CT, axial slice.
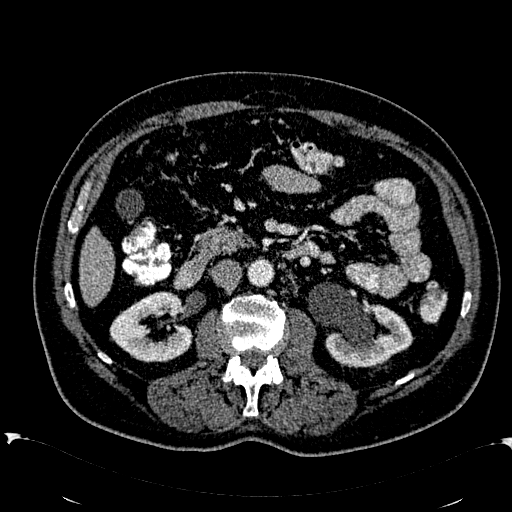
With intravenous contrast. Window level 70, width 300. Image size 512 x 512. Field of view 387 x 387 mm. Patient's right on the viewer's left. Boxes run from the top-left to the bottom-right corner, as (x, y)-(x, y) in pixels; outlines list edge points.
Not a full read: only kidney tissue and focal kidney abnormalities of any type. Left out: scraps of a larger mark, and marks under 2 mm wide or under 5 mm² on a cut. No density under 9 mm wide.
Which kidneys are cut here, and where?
Right kidney tissue: outline (157, 292) (168, 292) (173, 294) (179, 298) (181, 307) (178, 309) (161, 309) (156, 315) (149, 316) (147, 319) (142, 321) (139, 324) (149, 329) (148, 337) (150, 339) (157, 341) (164, 341) (173, 334) (177, 330) (177, 327) (179, 326) (189, 327) (192, 337) (190, 346) (186, 352) (178, 357) (167, 361) (146, 362) (136, 358) (121, 348) (113, 340) (110, 328) (114, 320) (133, 304) (148, 295). Left kidney tissue: outline (374, 304) (380, 304) (381, 306) (389, 308) (391, 311) (396, 312) (399, 316) (401, 316) (410, 329) (411, 335) (413, 336) (413, 343) (405, 351) (398, 353) (397, 355) (391, 357) (388, 361) (380, 365) (349, 366) (340, 364) (338, 361) (336, 361) (329, 355) (328, 350) (325, 347) (328, 336) (332, 333) (337, 333) (338, 335) (343, 336) (346, 341) (348, 341) (350, 344) (355, 345) (356, 347) (362, 347) (363, 345) (368, 345) (378, 337) (388, 334) (389, 330) (386, 328) (386, 326) (374, 318) (374, 316) (370, 312) (370, 306) (373, 306).
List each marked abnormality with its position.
No focal abnormality is recorded in either kidney on this cut.